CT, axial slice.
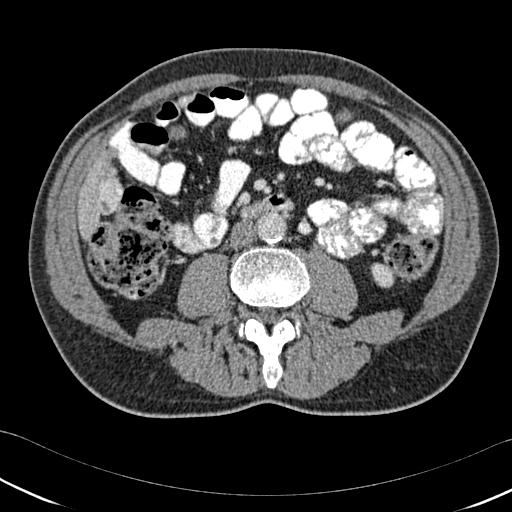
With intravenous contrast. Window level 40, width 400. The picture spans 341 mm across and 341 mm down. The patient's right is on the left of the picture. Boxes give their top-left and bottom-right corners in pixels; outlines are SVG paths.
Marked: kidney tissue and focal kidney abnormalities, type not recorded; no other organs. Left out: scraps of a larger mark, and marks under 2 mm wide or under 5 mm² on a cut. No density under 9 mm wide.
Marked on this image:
This cut lies at the very end of the right kidney. The left renal parenchyma is at x1=369 y1=261 x2=395 y2=289; the slice crosses its lower third.
No focal abnormality is marked in the left kidney on this image.